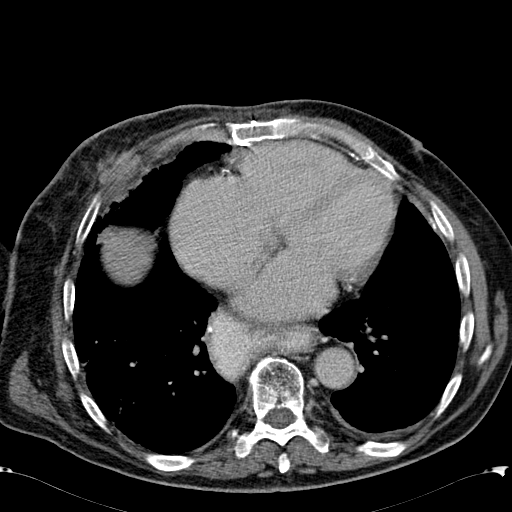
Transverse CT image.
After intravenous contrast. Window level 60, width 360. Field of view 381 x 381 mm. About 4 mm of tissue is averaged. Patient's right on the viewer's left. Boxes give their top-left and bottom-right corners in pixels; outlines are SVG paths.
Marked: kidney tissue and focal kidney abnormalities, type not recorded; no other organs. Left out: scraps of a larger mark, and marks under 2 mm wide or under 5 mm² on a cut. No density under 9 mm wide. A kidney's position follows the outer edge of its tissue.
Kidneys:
This slice is roughly 9 cm above the level of the kidneys and shows no kidney.